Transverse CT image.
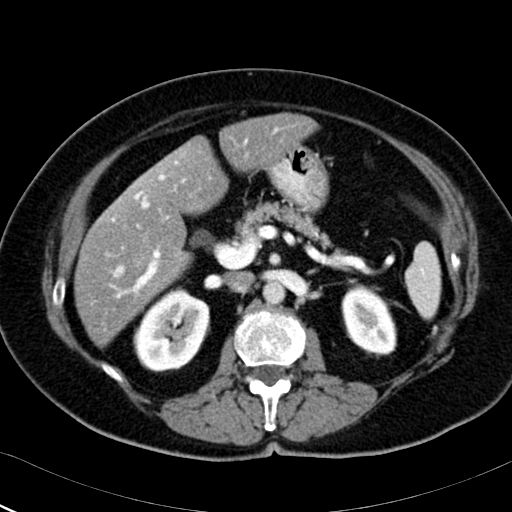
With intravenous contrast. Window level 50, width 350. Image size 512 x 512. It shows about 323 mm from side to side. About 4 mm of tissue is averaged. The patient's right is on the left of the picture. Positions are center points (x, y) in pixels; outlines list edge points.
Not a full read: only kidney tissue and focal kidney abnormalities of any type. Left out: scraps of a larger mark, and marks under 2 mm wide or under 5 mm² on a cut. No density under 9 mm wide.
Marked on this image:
Right kidney tissue: outline (174, 291) (183, 291) (190, 297) (205, 303) (209, 308) (209, 322) (205, 331) (204, 339) (200, 344) (197, 352) (187, 362) (179, 368) (155, 371) (154, 369) (150, 368) (142, 362) (139, 355) (136, 338) (138, 331) (147, 314) (163, 299), cut through its upper pole. Left kidney tissue: outline (354, 290) (362, 290) (375, 295) (379, 297) (384, 303) (389, 312) (395, 332) (394, 349) (391, 352) (380, 353) (367, 351) (367, 349) (356, 343) (350, 335) (344, 313) (344, 301) (346, 296); the slice crosses its upper pole.
No lesion is recorded in either kidney on this cut.